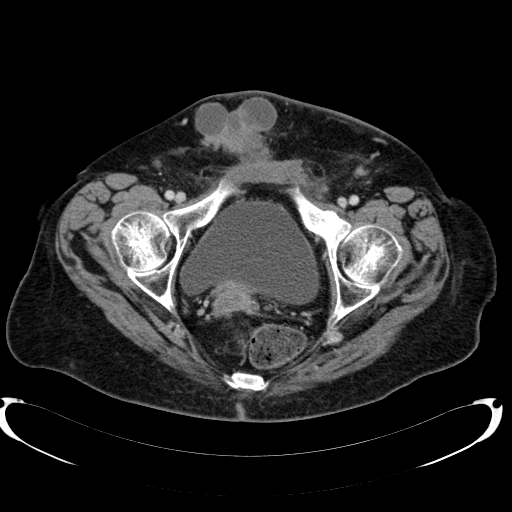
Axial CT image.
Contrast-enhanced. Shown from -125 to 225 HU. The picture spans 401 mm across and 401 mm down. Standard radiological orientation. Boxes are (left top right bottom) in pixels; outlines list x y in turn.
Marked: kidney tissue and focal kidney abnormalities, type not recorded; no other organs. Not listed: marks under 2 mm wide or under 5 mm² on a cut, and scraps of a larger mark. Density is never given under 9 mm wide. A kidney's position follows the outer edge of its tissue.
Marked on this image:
This slice is about 14 cm below the level of the kidneys and shows no kidney.